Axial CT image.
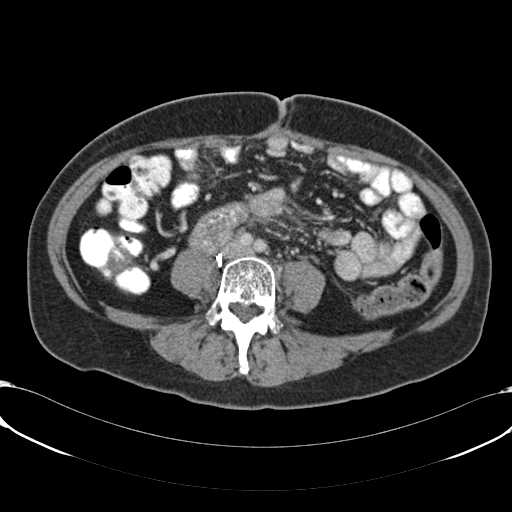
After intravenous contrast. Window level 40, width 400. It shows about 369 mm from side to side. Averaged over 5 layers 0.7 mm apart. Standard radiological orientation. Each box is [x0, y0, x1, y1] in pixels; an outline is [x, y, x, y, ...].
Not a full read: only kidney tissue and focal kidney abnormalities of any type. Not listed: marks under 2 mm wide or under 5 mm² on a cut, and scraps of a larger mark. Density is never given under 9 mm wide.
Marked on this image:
No kidney is on this slice, which lies less than 3 cm below the level of the kidneys.